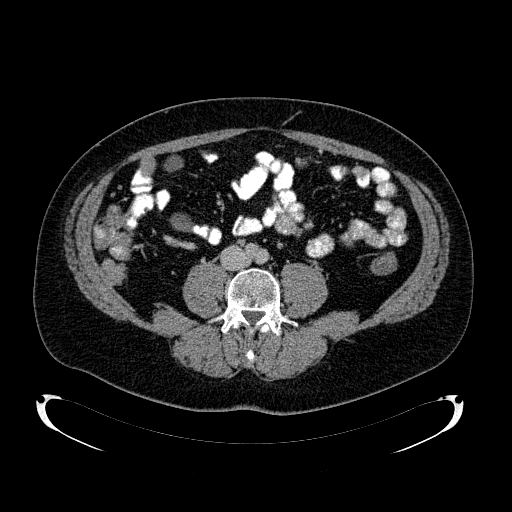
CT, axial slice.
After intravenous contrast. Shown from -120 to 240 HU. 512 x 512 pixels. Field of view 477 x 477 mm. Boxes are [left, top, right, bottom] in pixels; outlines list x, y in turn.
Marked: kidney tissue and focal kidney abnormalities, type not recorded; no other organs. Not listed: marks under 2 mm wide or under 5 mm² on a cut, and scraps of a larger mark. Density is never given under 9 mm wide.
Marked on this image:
No kidney is on this slice, which lies roughly 3 cm below the level of the kidneys.